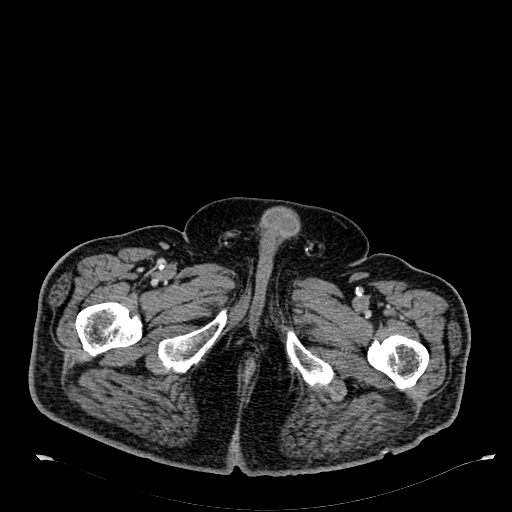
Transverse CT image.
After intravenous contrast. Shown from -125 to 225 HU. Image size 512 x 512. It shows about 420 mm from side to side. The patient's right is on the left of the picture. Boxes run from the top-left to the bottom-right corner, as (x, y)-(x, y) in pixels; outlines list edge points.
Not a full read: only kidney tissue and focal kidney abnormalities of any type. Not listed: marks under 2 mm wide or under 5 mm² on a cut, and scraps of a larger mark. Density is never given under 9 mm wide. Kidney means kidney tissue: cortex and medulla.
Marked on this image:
This slice is roughly 26 cm below the level of the kidneys and shows no kidney.